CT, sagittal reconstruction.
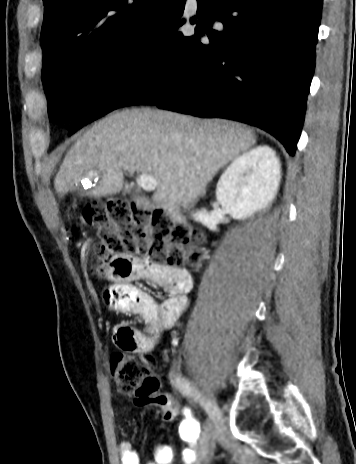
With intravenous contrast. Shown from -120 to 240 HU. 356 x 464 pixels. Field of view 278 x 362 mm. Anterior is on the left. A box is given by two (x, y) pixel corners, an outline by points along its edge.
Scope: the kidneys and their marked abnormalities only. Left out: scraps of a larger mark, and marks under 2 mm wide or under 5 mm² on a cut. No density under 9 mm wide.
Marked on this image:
The right renal parenchyma is at (215, 143)-(283, 221).
No focal abnormality is marked in the right kidney on this image.